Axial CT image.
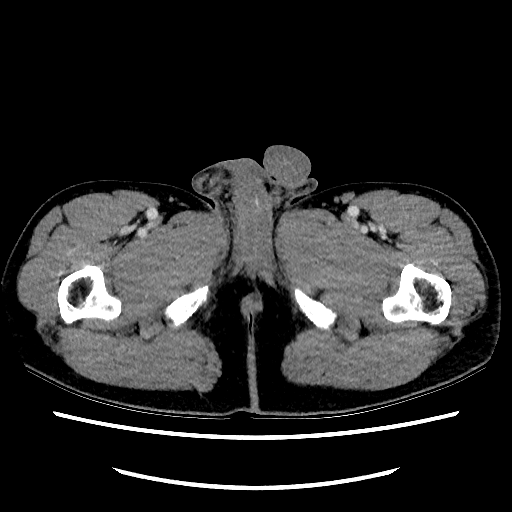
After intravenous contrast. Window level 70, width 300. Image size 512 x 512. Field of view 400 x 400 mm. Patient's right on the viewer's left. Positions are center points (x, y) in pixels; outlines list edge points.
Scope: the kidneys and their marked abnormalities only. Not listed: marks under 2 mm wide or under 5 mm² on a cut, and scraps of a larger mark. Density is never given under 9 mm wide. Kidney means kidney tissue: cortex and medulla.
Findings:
The slice lies below the level of the kidneys, by roughly 27 cm; no kidney tissue is cut.